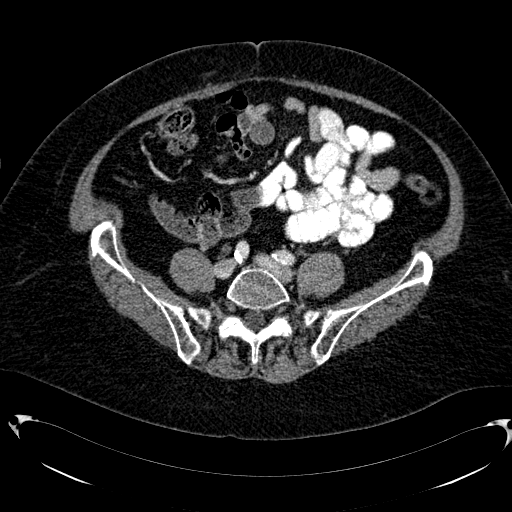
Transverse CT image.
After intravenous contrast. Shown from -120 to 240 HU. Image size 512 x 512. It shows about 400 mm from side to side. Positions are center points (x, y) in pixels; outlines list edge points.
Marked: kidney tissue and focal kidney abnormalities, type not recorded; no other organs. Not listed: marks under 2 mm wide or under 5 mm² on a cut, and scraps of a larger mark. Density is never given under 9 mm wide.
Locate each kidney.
This slice is about 3 cm below the level of the kidneys and shows no kidney.
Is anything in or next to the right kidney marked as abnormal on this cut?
No.
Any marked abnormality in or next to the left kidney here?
No.